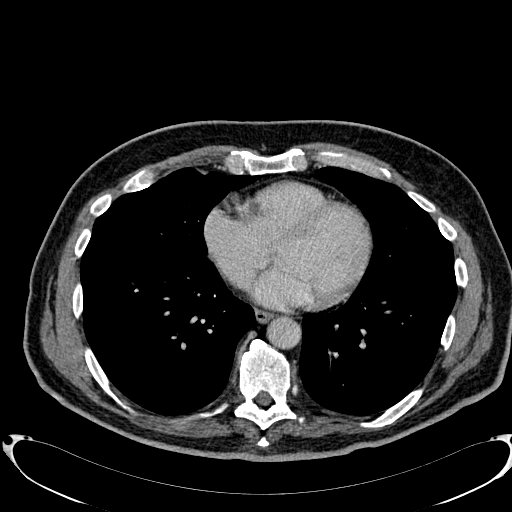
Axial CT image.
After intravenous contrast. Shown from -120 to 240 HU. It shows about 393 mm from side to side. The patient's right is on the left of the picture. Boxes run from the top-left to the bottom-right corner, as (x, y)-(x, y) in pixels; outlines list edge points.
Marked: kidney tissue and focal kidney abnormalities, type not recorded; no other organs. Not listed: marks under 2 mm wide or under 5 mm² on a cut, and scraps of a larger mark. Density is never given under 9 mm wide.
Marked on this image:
This slice is roughly 11 cm above the level of the kidneys and shows no kidney.